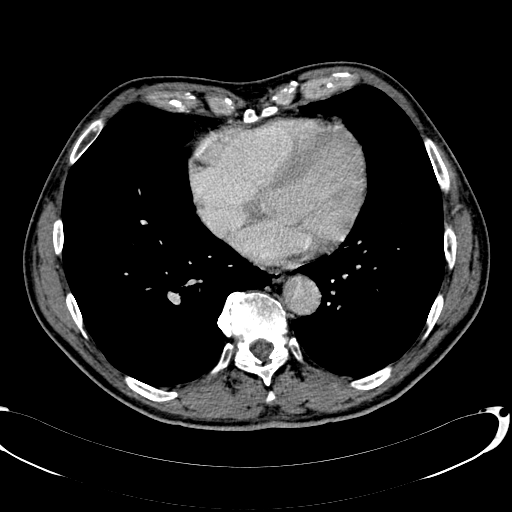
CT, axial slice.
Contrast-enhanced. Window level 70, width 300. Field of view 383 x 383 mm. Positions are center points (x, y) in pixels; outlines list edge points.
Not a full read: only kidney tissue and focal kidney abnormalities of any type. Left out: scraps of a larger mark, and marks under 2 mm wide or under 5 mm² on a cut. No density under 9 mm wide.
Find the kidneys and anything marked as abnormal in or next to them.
The slice lies above the level of the kidneys, by about 10 cm; no kidney tissue is cut.